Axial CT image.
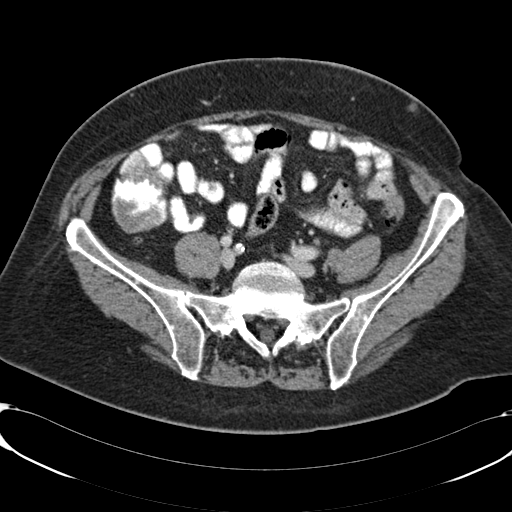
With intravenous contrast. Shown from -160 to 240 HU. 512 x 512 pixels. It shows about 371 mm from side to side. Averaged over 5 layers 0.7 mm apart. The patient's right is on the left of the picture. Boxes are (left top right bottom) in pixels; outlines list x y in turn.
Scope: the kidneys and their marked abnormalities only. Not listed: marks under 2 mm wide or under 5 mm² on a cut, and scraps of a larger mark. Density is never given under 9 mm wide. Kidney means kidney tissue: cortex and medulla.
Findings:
No kidney is on this slice, which lies roughly 6 cm below the level of the kidneys.